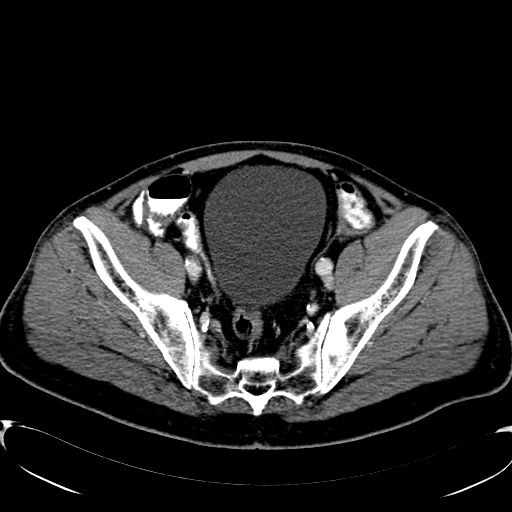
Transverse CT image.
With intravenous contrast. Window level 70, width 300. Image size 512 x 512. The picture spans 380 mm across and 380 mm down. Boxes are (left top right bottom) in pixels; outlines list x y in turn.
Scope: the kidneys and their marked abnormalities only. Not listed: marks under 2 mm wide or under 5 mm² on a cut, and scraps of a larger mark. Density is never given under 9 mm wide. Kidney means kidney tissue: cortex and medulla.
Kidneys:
No kidney is on this slice, which lies roughly 12 cm below the level of the kidney.